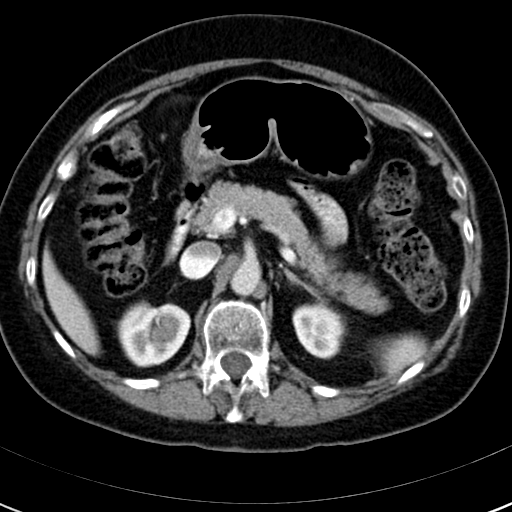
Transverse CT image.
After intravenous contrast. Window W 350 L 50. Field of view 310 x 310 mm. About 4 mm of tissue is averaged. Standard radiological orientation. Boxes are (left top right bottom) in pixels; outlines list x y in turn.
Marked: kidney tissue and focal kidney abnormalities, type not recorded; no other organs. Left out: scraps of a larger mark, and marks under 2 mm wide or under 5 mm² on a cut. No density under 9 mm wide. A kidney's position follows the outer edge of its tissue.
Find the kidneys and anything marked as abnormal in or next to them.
The right renal parenchyma is at (119 302 193 368); the slice crosses its upper pole. The left renal parenchyma is at (291 304 343 359), cut through its upper pole.
No abnormality is recorded in either kidney on this cut.